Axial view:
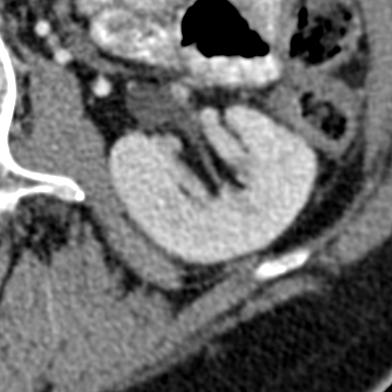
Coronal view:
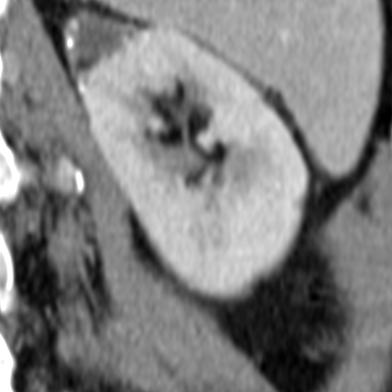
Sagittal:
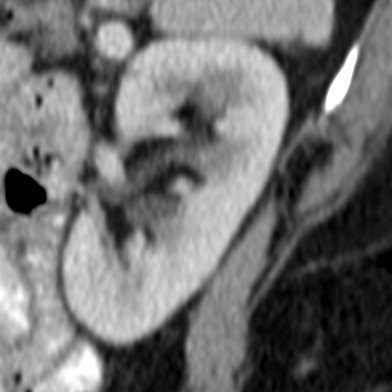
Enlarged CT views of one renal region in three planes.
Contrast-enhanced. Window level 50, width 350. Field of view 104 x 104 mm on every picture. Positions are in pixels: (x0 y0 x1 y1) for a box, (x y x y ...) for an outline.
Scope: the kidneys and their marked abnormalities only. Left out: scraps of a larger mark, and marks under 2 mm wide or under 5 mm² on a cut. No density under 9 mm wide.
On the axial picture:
Left kidney tissue: outline (232 108 248 108 251 111 256 111 259 116 272 119 277 126 287 129 290 134 298 137 315 154 315 178 312 181 312 191 307 199 307 204 299 210 299 215 295 216 288 228 278 234 272 242 269 242 267 247 256 250 253 255 230 258 227 263 190 263 187 258 172 255 166 247 161 247 142 228 141 222 129 212 126 199 121 197 118 188 115 162 110 159 110 154 115 151 116 145 122 137 131 134 159 137 163 146 170 148 171 154 181 164 181 174 186 177 189 185 199 195 219 197 223 190 237 189 241 185 242 177 247 172 246 154 241 150 239 137 234 134 228 117 228 112), cut through its mid portion.
The left kidney shows no marked lesion here.
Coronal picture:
Left kidney tissue: outline (151 30 178 30 190 36 215 57 232 65 244 75 288 128 306 167 307 191 302 203 301 219 288 252 276 267 259 278 251 288 231 298 215 298 187 286 163 263 150 243 125 190 101 151 93 130 91 116 85 106 85 71 98 60 108 56 129 37 143 35).
The left kidney shows no marked lesion here.
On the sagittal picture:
Left kidney tissue: outline (228 36 244 41 264 52 282 73 288 88 289 118 284 124 281 144 269 169 264 187 240 223 219 264 203 286 184 301 166 321 135 343 124 346 107 344 79 321 67 299 64 288 64 252 75 223 82 216 101 217 103 230 108 236 111 248 122 262 129 246 132 243 148 241 156 227 176 207 180 196 199 181 202 175 203 156 215 139 217 120 216 112 207 106 204 99 201 96 194 95 184 99 175 113 159 124 154 135 129 140 121 132 117 119 117 101 122 78 129 67 157 42 171 39).
The left kidney shows no marked lesion here.